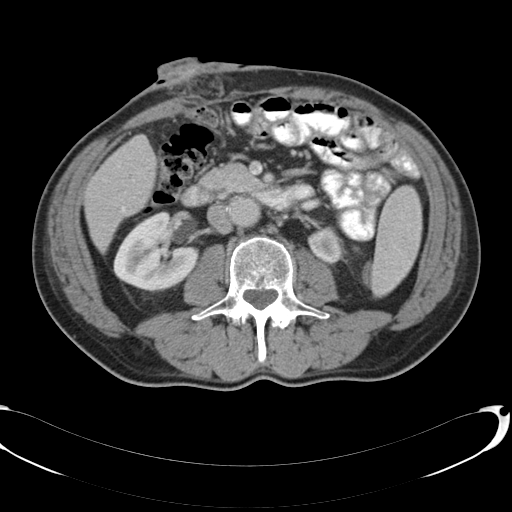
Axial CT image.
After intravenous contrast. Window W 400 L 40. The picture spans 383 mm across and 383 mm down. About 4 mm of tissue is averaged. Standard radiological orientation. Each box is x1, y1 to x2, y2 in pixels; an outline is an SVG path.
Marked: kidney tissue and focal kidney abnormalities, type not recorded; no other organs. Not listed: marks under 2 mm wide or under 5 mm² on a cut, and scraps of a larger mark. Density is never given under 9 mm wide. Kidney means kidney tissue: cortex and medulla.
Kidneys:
Right kidney tissue: outline M159 213H167L170 217V222L168 223L167 227V238L163 239L158 244V248L160 250H167L160 258V261H170L172 253L176 249H181L182 247H195L198 250V258L193 270L176 285L168 287L164 290H143L141 287L130 285L129 283L122 281L115 274L114 261L120 245L128 236V234L140 223L150 218L152 215Z, cut through its interpolar region. Left kidney tissue: outline M324 229L333 230L334 233L340 238L341 242L342 249L341 258L338 261L333 263L326 262L323 259L317 257L311 251L309 246L310 235L316 233L319 230Z, at the level of its upper pole.
No focal abnormality is marked in either kidney on this image.